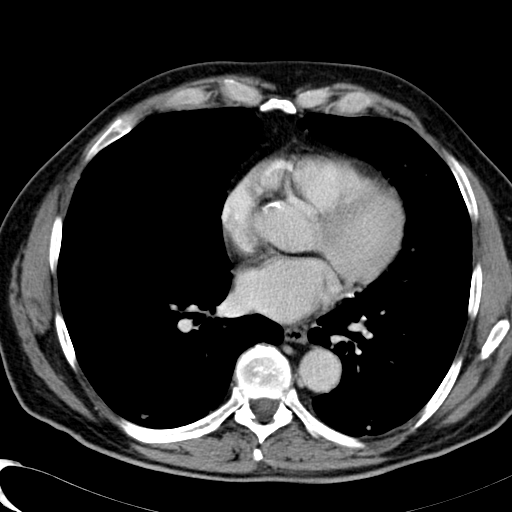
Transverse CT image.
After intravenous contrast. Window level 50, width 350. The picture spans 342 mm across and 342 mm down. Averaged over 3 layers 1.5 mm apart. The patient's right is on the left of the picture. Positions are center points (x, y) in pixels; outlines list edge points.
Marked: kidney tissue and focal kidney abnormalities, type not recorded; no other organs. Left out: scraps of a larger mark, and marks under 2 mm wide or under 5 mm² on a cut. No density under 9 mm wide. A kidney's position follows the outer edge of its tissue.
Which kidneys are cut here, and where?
No kidney is on this slice, which lies roughly 11 cm above the level of the kidneys.
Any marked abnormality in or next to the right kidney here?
No.
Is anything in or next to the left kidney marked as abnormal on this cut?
No.